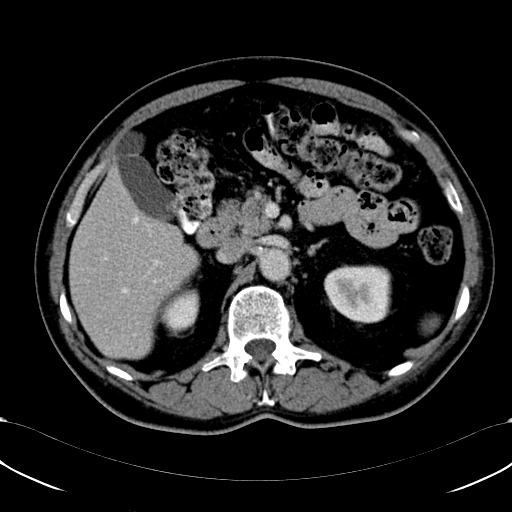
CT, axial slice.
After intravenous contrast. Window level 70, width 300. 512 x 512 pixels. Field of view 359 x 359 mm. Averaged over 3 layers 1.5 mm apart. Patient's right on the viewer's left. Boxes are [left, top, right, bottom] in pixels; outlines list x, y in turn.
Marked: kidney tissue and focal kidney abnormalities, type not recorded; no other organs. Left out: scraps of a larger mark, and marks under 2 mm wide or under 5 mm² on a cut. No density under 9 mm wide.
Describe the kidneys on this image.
Right kidney tissue: outline [191, 291, 197, 292, 198, 295, 198, 311, 195, 321, 193, 324, 184, 328, 173, 329, 168, 327, 167, 322, 164, 319, 165, 311, 173, 303, 175, 299, 182, 297, 184, 294], at the level of its upper pole. Left kidney tissue: outline [342, 267, 378, 267, 388, 272, 389, 305, 388, 311, 386, 312, 384, 318, 380, 319, 377, 322, 354, 321, 353, 319, 349, 319, 342, 315, 331, 304, 331, 302, 329, 301, 327, 291, 325, 290, 325, 278, 327, 277, 329, 272, 337, 270, 338, 268], cut through its upper pole.
No abnormality is recorded in either kidney on this cut.